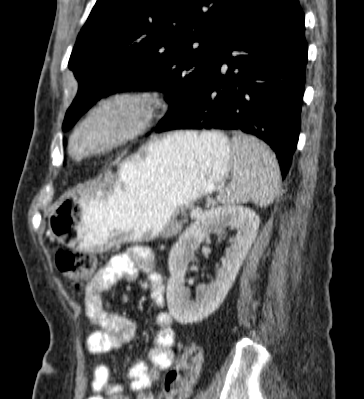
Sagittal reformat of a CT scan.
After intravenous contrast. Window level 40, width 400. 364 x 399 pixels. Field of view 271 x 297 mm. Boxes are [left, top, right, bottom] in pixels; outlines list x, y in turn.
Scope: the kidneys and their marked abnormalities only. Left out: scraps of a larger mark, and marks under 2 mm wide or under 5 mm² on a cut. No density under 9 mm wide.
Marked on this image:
Left kidney [164, 204, 262, 327].
No lesion is recorded in the left kidney on this cut.